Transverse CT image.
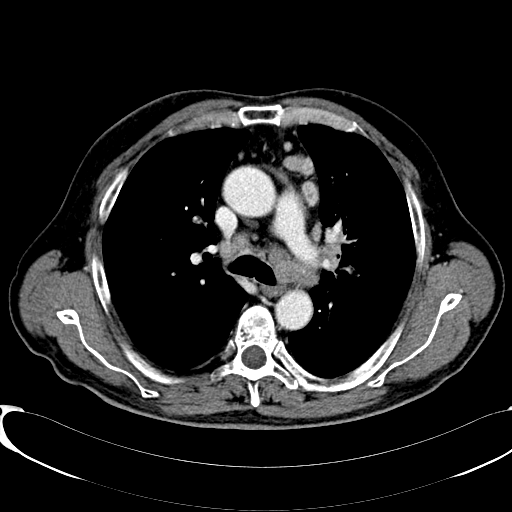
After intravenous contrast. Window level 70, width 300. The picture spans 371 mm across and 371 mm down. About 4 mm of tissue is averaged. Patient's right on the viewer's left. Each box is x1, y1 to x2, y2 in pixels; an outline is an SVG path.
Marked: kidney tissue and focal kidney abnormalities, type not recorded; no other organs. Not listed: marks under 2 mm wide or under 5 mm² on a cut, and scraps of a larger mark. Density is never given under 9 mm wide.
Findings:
The slice lies above the level of the kidneys, by roughly 16 cm; no kidney tissue is cut.